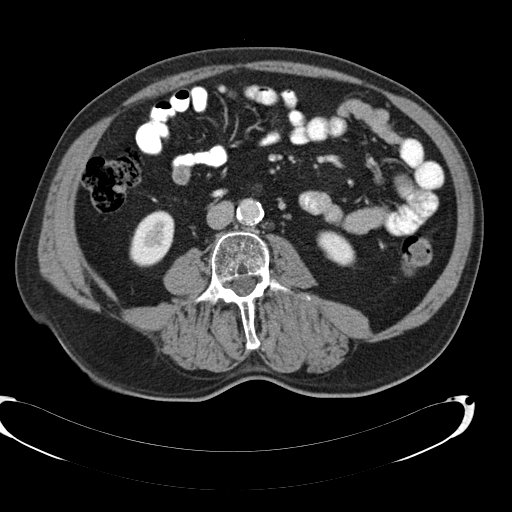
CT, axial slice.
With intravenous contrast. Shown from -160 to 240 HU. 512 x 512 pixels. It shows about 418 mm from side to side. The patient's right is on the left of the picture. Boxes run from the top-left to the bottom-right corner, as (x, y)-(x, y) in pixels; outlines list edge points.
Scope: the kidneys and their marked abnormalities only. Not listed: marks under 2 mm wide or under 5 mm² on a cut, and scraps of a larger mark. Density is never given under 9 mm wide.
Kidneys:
Right kidney (129, 210)-(176, 268), cut through its lower pole. The left renal parenchyma is at (315, 230)-(357, 268), cut through its lower pole.
No focal abnormality is recorded in either kidney on this cut.